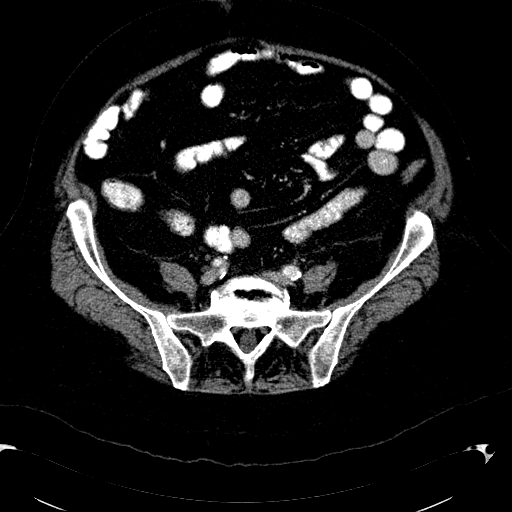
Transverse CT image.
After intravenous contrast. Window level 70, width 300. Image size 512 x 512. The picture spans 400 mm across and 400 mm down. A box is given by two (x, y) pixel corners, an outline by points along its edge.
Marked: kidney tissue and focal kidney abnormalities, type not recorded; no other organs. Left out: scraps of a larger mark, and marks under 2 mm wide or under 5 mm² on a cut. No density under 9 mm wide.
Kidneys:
This slice is about 6 cm below the level of the kidneys and shows no kidney.